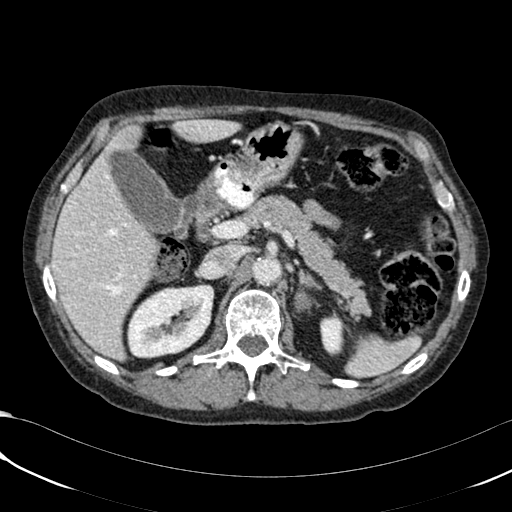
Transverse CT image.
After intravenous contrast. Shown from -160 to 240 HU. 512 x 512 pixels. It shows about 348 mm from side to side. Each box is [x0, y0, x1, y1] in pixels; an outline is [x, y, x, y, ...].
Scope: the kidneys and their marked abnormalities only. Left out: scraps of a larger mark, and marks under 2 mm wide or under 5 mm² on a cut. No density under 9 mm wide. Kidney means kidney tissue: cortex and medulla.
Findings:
The right renal parenchyma is at [126, 283, 216, 360]; the slice crosses its upper pole. Left kidney [319, 315, 345, 357]; the slice crosses its upper pole.
No focal abnormality is marked in either kidney on this image.